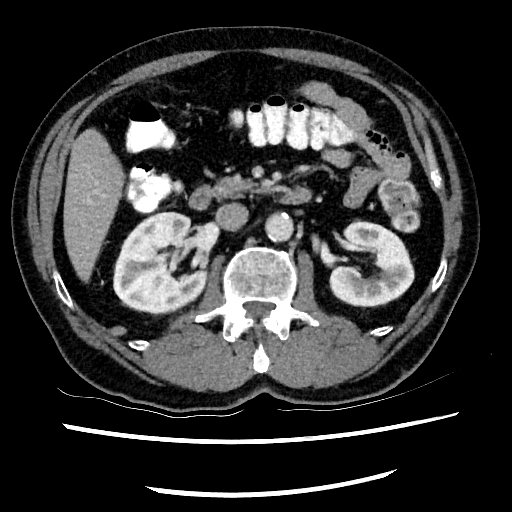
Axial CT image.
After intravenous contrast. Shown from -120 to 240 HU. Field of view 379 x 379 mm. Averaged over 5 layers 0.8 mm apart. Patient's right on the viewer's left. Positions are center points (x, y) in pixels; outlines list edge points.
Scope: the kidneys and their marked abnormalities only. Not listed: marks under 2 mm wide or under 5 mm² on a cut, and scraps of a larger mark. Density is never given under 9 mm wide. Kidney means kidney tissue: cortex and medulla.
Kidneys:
Right kidney tissue: outline (162, 212) (178, 213) (188, 217) (190, 220) (188, 235) (184, 238) (173, 240) (172, 242) (166, 242) (158, 250) (157, 253) (166, 260) (166, 272) (174, 278) (176, 278) (177, 280) (179, 280) (186, 274) (192, 274) (199, 272) (200, 270) (205, 270) (207, 272) (207, 280) (205, 281) (203, 290) (195, 300) (191, 301) (184, 307) (177, 309) (176, 311) (158, 313) (155, 315) (154, 313) (150, 312) (139, 311) (138, 309) (131, 308) (129, 305) (124, 304) (118, 296) (118, 294) (115, 292) (115, 289) (113, 288) (113, 276) (115, 275) (116, 262) (118, 261) (120, 251) (122, 250) (124, 240) (127, 238) (127, 236) (140, 223) (144, 222) (149, 217) (157, 215) (158, 213). Left kidney tissue: outline (354, 222) (369, 222) (378, 224) (379, 226) (384, 227) (387, 230) (392, 231) (394, 234) (399, 236) (401, 241) (404, 243) (409, 255) (409, 260) (411, 261) (414, 269) (414, 279) (409, 288) (405, 291) (403, 295) (398, 297) (397, 299) (391, 300) (385, 304) (375, 305) (374, 307) (362, 307) (361, 305) (346, 303) (345, 301) (340, 300) (338, 297) (336, 297) (335, 294) (332, 292) (330, 277) (332, 270) (338, 268) (336, 267) (355, 267) (364, 278) (380, 278) (382, 276) (382, 270) (377, 265) (377, 251) (364, 248) (363, 249) (355, 245) (351, 245) (344, 238) (344, 228); the slice crosses its mid portion.
No abnormality is recorded in either kidney on this cut.